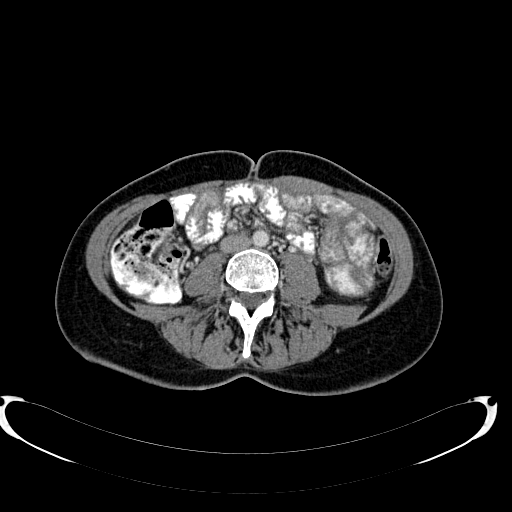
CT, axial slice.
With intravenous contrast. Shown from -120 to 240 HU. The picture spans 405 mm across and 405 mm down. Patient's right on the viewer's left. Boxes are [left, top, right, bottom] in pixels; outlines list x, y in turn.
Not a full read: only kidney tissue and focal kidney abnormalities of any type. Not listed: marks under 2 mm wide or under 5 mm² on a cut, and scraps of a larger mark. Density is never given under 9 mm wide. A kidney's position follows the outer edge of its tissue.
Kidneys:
This slice is less than 3 cm below the level of the kidney and shows no kidney.